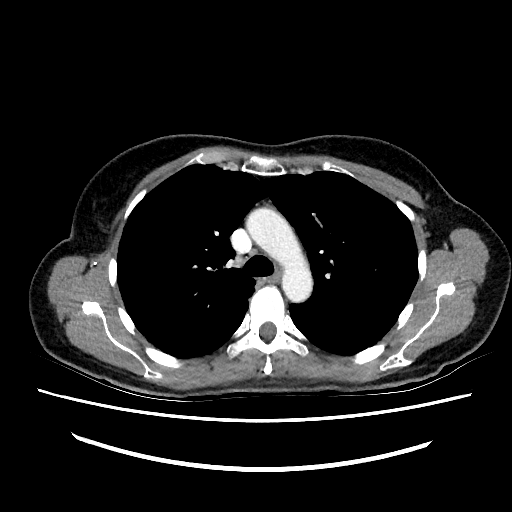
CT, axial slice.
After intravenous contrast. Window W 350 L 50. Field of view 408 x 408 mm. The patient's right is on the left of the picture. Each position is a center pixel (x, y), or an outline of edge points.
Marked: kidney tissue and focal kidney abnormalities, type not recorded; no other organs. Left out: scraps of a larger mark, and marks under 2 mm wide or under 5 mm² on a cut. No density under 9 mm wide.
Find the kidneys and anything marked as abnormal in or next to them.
No kidney is on this slice, which lies roughly 18 cm above the level of the kidneys.